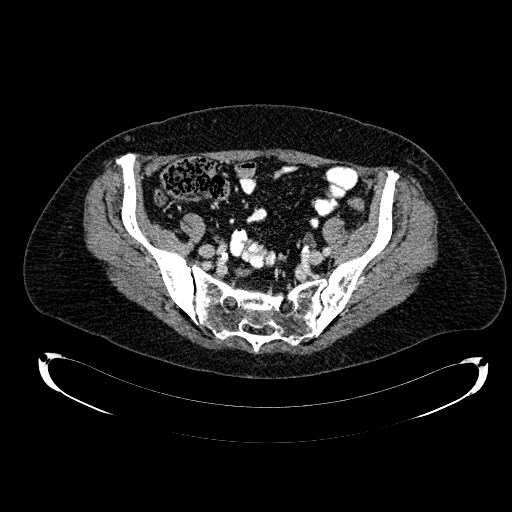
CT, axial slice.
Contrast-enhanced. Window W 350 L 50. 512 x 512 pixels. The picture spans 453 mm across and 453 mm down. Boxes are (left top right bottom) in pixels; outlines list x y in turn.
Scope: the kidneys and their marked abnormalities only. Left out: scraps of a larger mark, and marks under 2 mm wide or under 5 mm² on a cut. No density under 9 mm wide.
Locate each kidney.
No kidney is on this slice, which lies about 7 cm below the level of the kidneys.
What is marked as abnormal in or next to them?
None.